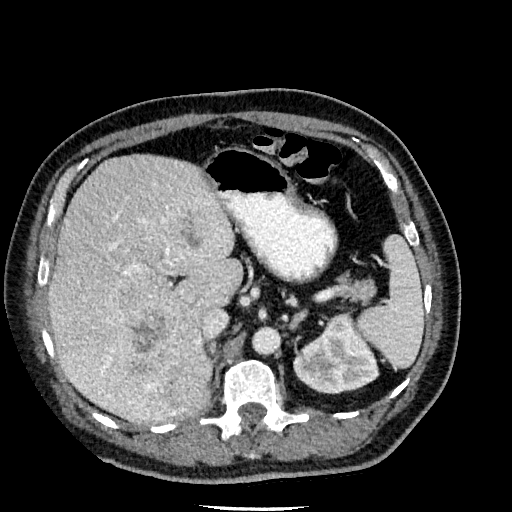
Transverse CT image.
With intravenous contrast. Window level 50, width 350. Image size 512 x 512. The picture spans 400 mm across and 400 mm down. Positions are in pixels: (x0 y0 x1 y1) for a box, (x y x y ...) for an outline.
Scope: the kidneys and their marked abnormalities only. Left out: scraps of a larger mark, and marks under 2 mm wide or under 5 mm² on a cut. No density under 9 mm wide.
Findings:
No right kidney on this image. Left kidney (292 314 379 395), cut through its upper pole.
No focal abnormality is marked in the left kidney on this image.